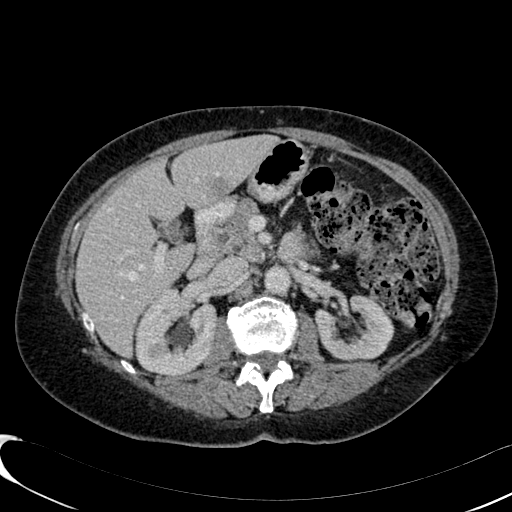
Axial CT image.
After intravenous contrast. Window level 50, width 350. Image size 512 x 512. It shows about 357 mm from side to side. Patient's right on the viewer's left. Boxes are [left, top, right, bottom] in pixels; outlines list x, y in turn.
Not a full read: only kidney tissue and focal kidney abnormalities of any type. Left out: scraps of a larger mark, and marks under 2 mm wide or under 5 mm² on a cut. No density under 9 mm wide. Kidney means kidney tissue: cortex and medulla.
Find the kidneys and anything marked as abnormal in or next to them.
Right kidney [134, 286, 219, 376]. The left renal parenchyma is at [314, 293, 396, 362].
No focal abnormality is marked in either kidney on this image.